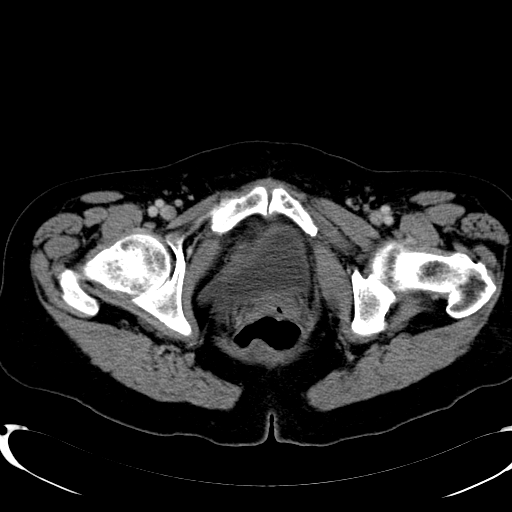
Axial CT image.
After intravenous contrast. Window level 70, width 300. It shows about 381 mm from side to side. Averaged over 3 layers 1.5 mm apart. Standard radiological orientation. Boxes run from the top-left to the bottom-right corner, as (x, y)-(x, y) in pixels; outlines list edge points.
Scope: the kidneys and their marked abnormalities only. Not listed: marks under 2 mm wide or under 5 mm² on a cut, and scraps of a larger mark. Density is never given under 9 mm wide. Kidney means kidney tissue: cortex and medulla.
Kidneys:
This slice is roughly 17 cm below the level of the kidneys and shows no kidney.